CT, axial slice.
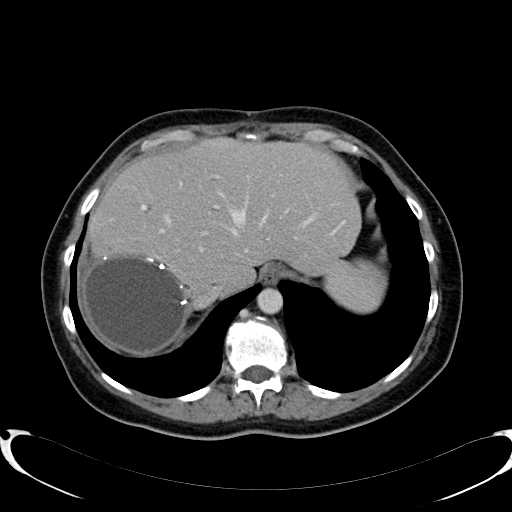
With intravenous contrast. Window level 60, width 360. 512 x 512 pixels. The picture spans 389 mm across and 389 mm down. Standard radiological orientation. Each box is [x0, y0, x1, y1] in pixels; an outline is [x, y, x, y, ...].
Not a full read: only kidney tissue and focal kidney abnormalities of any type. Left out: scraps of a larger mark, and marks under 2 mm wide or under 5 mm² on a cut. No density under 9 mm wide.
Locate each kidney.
This slice is less than 3 cm above the level of the kidneys and shows no kidney.
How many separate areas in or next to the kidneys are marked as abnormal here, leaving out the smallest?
None.